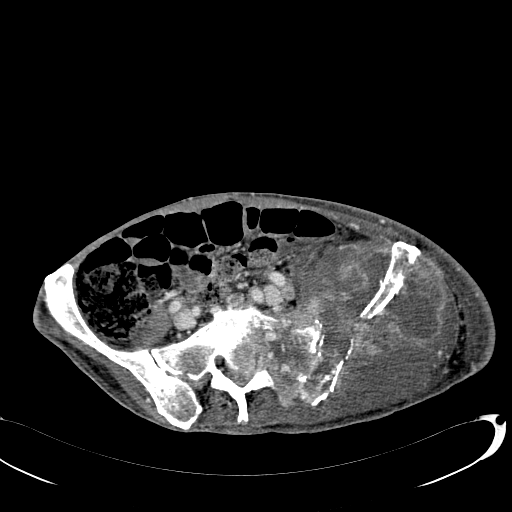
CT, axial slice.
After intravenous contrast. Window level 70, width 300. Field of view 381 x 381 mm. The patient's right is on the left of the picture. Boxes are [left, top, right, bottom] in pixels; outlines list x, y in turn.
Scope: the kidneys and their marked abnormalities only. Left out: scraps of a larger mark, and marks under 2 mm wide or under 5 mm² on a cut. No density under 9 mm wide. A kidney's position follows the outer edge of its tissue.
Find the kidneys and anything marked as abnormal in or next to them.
This slice is about 3 cm below the level of the kidney and shows no kidney.